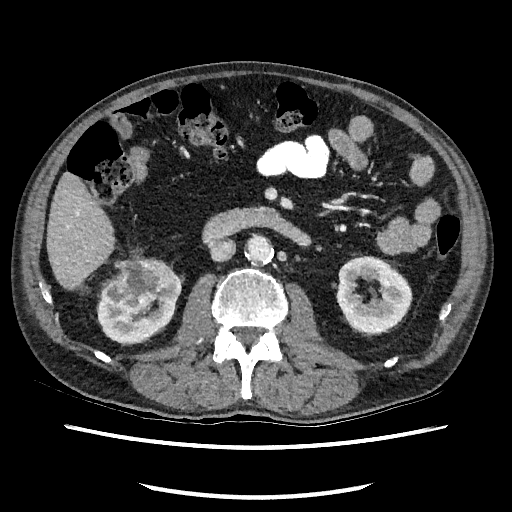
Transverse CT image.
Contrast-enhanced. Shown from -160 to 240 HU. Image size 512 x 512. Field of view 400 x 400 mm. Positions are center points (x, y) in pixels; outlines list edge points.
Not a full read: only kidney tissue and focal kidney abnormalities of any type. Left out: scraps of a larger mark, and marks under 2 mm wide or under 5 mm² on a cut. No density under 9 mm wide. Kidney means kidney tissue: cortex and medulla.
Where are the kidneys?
Right kidney tissue: outline (128, 259) (150, 259) (164, 264) (172, 271) (174, 275) (178, 277) (182, 288) (175, 304) (173, 316) (163, 328) (147, 339) (132, 343) (123, 343) (111, 339) (104, 332) (104, 328) (99, 321) (99, 305) (102, 297) (102, 292) (106, 286) (106, 283) (112, 279) (115, 276) (115, 274) (119, 271) (116, 268) (117, 263). Left kidney tissue: outline (356, 257) (374, 257) (375, 259) (384, 261) (391, 268) (396, 270) (400, 275) (402, 275) (406, 279) (407, 283) (410, 285) (412, 297) (410, 307) (408, 308) (406, 315) (403, 317) (403, 319) (396, 326) (388, 330) (387, 332) (378, 334) (367, 334) (352, 328) (346, 320) (346, 318) (344, 317) (342, 309) (339, 306) (337, 300) (339, 286) (339, 271) (344, 264) (346, 264) (348, 261) (355, 259).
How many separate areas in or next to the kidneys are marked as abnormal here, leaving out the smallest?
One.
- 45 x 35 mm abnormality of the right kidney, anterior part, outline (129, 262) (137, 262) (143, 266) (145, 270) (151, 270) (153, 272) (154, 271) (153, 273) (158, 276) (157, 277) (159, 279) (157, 283) (158, 286) (156, 289) (165, 289) (166, 293) (164, 295) (157, 293) (152, 295) (150, 292) (142, 294) (138, 297) (138, 307) (129, 306) (123, 303) (116, 303) (112, 301) (108, 297) (108, 289) (110, 287) (116, 286) (119, 289) (120, 293) (122, 293) (127, 287) (126, 279) (128, 276) (125, 273) (125, 266); about 40 HU inside, hypodense to the adjacent parenchyma (115 HU).
The left kidney shows no marked abnormality here.